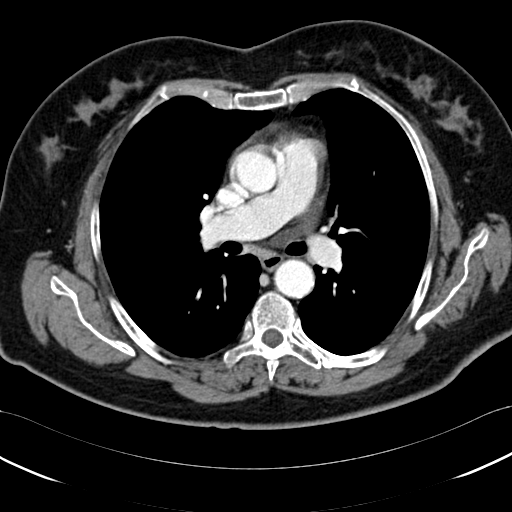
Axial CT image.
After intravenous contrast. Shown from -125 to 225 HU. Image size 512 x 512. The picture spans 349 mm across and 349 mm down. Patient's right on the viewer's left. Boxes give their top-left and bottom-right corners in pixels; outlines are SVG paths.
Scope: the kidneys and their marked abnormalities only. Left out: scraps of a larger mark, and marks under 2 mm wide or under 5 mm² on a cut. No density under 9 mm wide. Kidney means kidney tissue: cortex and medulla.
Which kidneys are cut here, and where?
The slice lies above the level of the kidneys, by about 12 cm; no kidney tissue is cut.
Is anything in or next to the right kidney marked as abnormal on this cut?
No.
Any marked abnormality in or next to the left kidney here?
No.